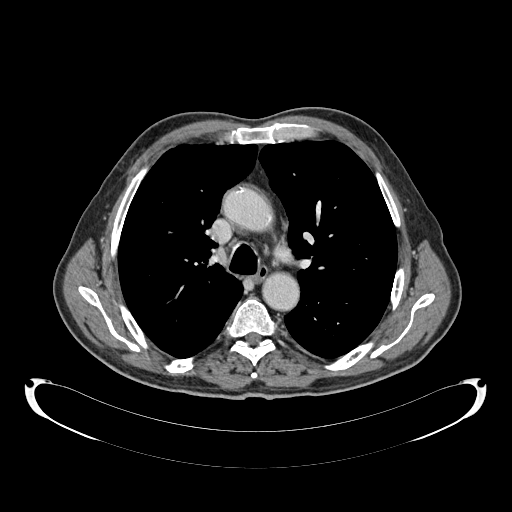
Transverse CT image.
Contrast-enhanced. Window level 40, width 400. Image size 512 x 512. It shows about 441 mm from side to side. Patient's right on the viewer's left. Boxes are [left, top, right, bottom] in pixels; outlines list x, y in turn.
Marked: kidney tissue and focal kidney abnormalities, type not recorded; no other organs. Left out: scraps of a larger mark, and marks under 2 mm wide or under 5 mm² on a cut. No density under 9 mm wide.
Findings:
The slice lies above the level of the kidneys, by about 17 cm; no kidney tissue is cut.